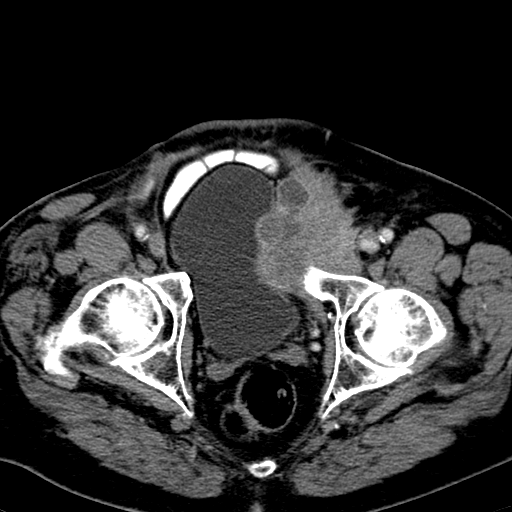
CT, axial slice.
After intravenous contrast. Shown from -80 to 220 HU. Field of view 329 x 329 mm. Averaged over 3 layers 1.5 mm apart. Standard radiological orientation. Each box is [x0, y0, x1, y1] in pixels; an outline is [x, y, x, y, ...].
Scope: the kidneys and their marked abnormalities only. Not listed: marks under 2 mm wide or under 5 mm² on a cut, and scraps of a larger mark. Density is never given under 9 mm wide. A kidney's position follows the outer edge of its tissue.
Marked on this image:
This slice is about 15 cm below the level of the kidneys and shows no kidney.